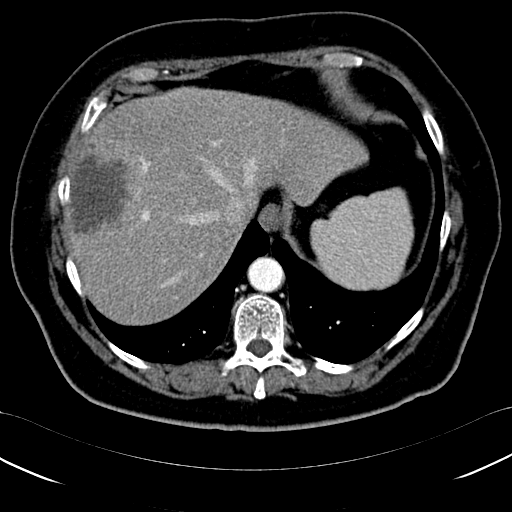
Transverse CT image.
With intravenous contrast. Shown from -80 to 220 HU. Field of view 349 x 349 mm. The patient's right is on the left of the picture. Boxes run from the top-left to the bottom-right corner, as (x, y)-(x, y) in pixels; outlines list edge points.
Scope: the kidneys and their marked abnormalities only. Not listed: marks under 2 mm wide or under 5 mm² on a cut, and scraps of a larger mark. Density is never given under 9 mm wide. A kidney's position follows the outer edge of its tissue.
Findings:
This slice is less than 3 cm above the level of the kidneys and shows no kidney.